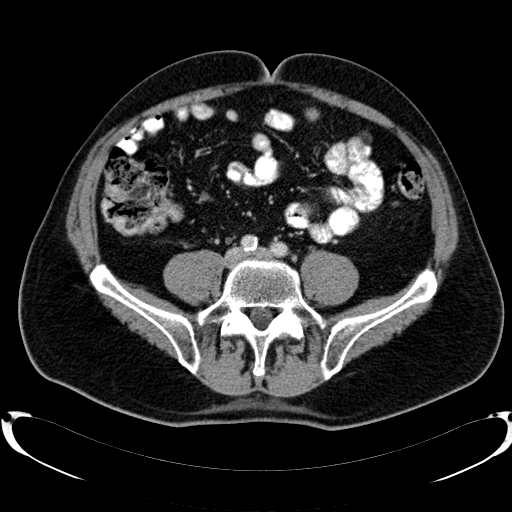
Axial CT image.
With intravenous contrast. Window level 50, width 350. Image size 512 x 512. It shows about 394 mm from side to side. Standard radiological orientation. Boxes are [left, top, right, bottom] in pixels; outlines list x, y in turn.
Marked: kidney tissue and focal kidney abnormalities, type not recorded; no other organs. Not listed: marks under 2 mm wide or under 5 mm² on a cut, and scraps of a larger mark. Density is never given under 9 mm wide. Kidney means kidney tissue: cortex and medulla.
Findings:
The slice lies below the level of the kidneys, by roughly 5 cm; no kidney tissue is cut.